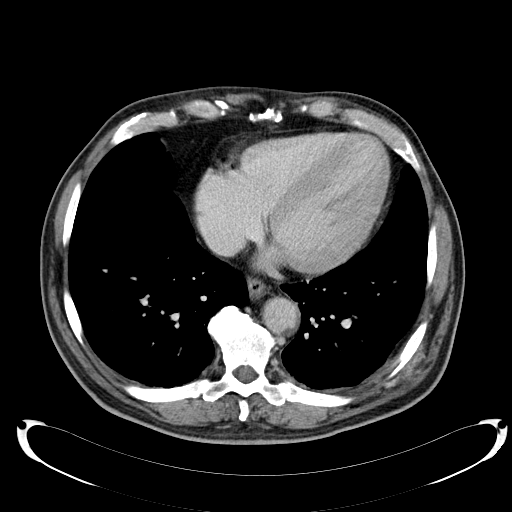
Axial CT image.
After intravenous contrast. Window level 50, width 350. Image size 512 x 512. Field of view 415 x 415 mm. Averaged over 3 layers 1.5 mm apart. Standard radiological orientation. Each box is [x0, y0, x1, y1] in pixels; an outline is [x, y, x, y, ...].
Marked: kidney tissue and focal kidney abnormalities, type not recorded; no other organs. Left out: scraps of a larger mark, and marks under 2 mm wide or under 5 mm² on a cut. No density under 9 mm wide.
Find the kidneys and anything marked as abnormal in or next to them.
No kidney is on this slice, which lies roughly 11 cm above the level of the kidneys.